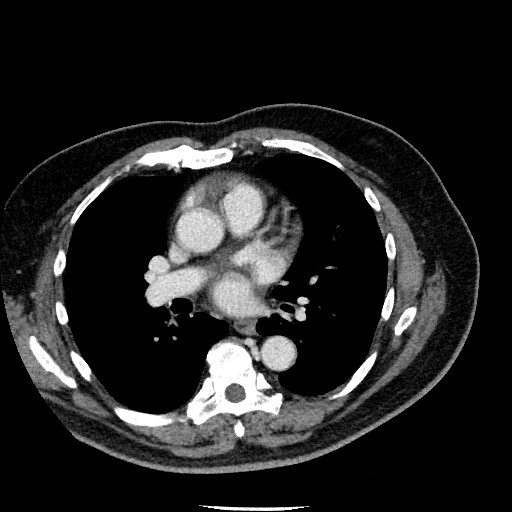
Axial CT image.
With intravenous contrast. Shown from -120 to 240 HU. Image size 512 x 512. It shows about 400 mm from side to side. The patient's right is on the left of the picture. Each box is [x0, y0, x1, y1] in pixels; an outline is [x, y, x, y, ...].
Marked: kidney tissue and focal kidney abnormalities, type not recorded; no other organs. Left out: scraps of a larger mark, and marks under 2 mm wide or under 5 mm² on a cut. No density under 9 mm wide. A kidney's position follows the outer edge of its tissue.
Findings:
This slice is about 11 cm above the level of the kidney and shows no kidney.